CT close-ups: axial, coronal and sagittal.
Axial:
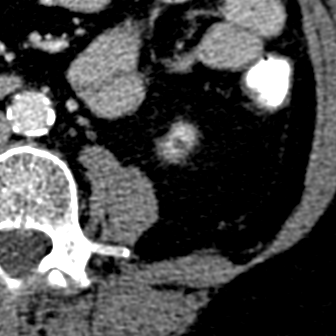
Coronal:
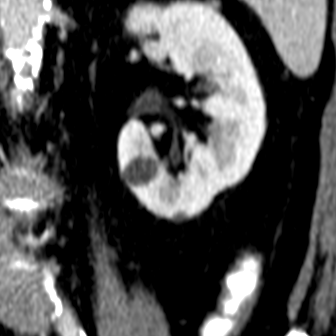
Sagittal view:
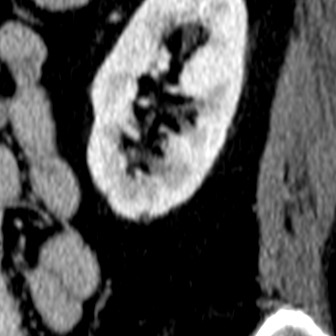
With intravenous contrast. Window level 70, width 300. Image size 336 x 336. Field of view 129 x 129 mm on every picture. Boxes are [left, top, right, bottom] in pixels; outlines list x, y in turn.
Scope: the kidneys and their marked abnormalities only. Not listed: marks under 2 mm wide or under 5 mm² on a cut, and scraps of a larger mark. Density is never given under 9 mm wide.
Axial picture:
Left kidney tissue: [152, 117, 201, 166]; the slice crosses its lower third.
The left kidney has a focal abnormality of 6 x 5 mm, at [171, 135, 189, 151].
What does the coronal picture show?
Left kidney tissue: outline [172, 2, 198, 2, 205, 4, 216, 8, 225, 17, 244, 43, 251, 58, 255, 75, 261, 85, 267, 113, 263, 134, 263, 144, 253, 166, 245, 178, 218, 195, 205, 210, 201, 211, 194, 218, 187, 218, 183, 211, 177, 212, 173, 218, 157, 218, 149, 212, 142, 201, 134, 193, 132, 187, 144, 186, 156, 176, 157, 167, 155, 164, 145, 159, 137, 159, 133, 161, 121, 173, 118, 166, 118, 141, 124, 125, 129, 120, 139, 120, 146, 126, 153, 140, 156, 152, 168, 166, 175, 178, 178, 178, 183, 173, 195, 151, 207, 143, 213, 134, 211, 129, 212, 119, 198, 108, 206, 98, 204, 84, 200, 79, 177, 72, 171, 58, 160, 50, 158, 46, 158, 37, 155, 34, 148, 31, 132, 33, 127, 29, 129, 15, 134, 5].
- The left kidney has a focal abnormality of 15 x 11 mm, medial lower third, at [118, 156, 159, 188].
- Left renal focal abnormality, at [172, 209, 188, 220]; under 5 mm on this cut.
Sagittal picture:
Left kidney tissue: [84, 0, 250, 225] (cut off by the picture's edge).
- Left renal focal abnormality, at [137, 209, 151, 220]; under 5 mm on this cut.
Axial [171, 135, 189, 151], coronal [172, 209, 188, 220] and sagittal [137, 209, 151, 220] show the same focal abnormality: left kidney, lower third, transverse 5 mm, AP 5 mm, craniocaudal 3 mm.